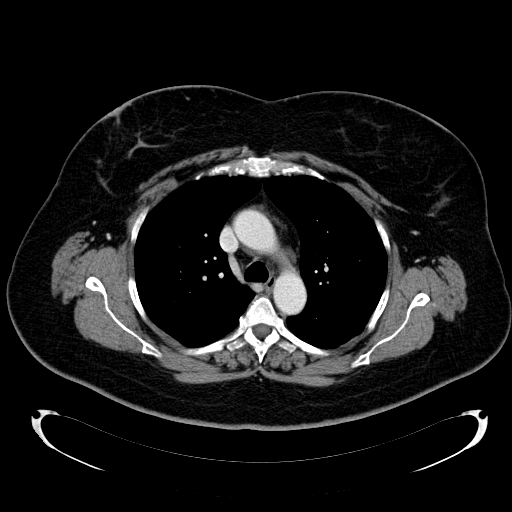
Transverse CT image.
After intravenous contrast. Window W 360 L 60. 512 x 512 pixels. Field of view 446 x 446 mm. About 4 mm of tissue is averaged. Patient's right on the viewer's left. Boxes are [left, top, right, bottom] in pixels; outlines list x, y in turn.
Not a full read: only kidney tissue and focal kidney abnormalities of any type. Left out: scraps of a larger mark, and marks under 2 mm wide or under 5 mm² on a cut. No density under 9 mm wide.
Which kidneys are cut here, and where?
No kidney is on this slice, which lies roughly 19 cm above the level of the kidneys.
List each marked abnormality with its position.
None.